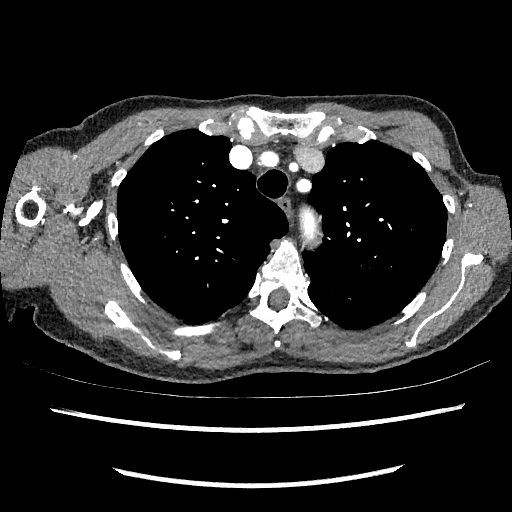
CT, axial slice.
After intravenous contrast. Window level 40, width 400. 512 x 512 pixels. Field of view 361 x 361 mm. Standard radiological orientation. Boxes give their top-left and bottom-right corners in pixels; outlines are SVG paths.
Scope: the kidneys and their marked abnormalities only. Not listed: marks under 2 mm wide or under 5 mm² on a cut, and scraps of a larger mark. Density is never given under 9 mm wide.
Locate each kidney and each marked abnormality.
No kidney is on this slice, which lies about 17 cm above the level of the kidneys.